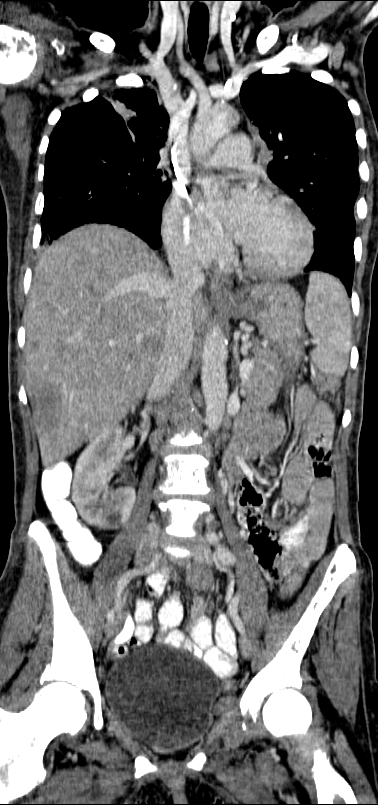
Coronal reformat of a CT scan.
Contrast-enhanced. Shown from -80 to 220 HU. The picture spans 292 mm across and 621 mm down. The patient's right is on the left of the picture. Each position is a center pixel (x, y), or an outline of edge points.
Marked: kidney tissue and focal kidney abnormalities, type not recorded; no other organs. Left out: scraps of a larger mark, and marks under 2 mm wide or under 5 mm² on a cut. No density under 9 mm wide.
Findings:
Right kidney tissue: outline (114, 427) (122, 428) (120, 436) (124, 439) (120, 441) (120, 449) (115, 449) (108, 455) (108, 466) (110, 478) (102, 486) (103, 490) (106, 494) (104, 494) (101, 497) (103, 498) (110, 498) (116, 492) (122, 489) (121, 488) (115, 486) (132, 486) (136, 493) (133, 501) (132, 511) (126, 523) (117, 529) (102, 529) (95, 525) (88, 525) (83, 519) (72, 498) (74, 484) (73, 477) (79, 455) (85, 451) (85, 448) (91, 444) (98, 434) (109, 428). No left kidney on this image.
Focal abnormality of the right kidney, lower third, 10 mm, at center (113, 519); mean about 10 HU, close to water in density.